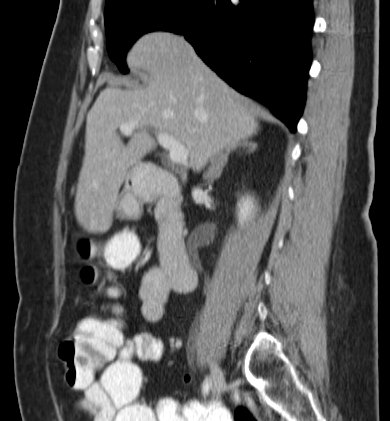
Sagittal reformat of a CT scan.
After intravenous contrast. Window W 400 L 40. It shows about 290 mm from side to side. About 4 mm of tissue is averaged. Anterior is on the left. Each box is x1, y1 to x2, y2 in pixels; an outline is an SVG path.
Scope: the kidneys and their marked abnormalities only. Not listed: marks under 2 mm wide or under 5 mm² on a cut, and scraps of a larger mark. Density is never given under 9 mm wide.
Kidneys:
The right renal parenchyma is at x1=236 y1=193 x2=258 y2=222.
The right kidney shows no marked focal lesion here.